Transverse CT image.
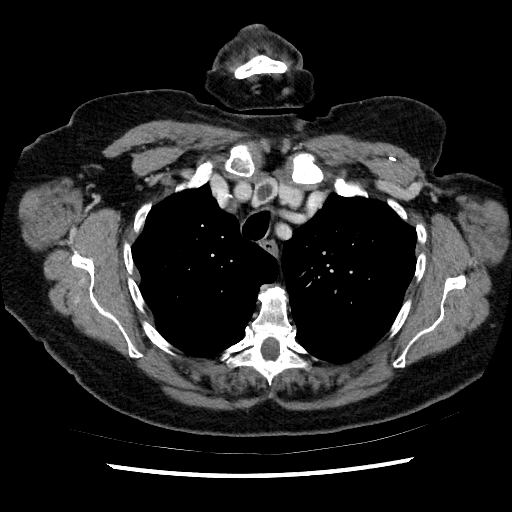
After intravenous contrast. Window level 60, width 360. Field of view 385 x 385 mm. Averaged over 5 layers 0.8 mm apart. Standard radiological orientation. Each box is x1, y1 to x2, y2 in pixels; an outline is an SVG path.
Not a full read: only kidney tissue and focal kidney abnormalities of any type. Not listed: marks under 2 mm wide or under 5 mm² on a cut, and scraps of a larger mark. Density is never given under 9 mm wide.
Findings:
The slice lies above the level of the kidneys, by about 16 cm; no kidney tissue is cut.